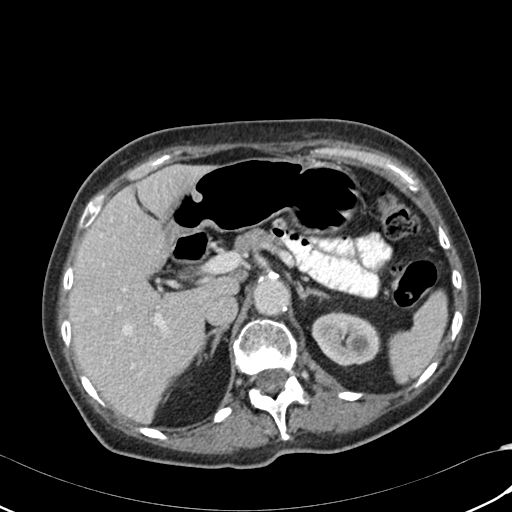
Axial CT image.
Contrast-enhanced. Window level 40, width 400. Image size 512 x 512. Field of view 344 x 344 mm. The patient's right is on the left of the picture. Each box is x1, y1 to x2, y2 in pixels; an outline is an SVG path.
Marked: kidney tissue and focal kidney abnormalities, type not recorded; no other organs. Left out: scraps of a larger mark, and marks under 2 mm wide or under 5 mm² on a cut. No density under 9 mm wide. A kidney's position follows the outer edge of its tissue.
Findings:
Only the very edge of the right kidney is cut. Left kidney x1=310 y1=312 x2=380 y2=367, cut through its upper third.
[{"finding": "focal lesion", "kidney": "left", "site": "lateral part", "size": "11 by 11 mm", "density": "attenuation near 20 HU, darker than the nearby kidney tissue (about 115 HU)", "location": "x1=350 y1=335 x2=369 y2=354"}]